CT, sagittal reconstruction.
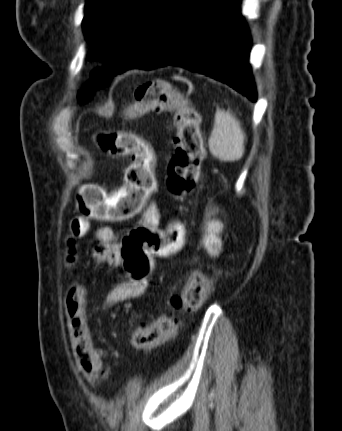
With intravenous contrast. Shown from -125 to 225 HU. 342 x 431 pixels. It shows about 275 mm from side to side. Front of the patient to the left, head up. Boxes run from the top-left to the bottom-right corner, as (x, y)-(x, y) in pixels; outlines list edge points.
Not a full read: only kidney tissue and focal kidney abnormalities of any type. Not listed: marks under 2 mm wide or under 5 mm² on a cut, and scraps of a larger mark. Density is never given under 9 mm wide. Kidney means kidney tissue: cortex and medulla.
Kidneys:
Left kidney tissue: (202, 218)-(225, 258).
8 by 7 mm focal lesion of the left kidney, at (202, 212)-(212, 223).